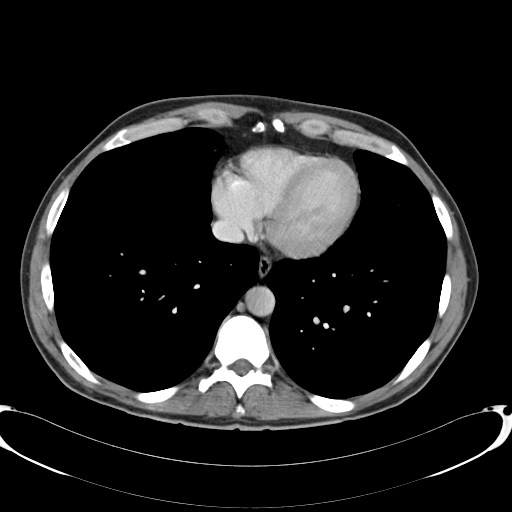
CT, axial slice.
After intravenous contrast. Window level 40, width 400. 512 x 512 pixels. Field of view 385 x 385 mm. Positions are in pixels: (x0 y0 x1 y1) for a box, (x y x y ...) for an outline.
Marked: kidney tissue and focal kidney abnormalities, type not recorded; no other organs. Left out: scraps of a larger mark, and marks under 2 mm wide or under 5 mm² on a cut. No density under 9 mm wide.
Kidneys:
The slice lies above the level of the kidneys, by about 9 cm; no kidney tissue is cut.